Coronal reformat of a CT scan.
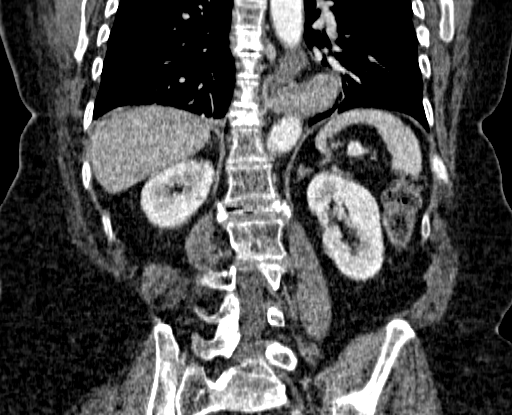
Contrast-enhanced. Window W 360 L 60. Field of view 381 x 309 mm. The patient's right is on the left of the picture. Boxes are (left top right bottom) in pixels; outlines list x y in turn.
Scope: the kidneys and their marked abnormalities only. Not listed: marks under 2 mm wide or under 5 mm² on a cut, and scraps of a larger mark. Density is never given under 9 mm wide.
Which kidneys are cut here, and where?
Right kidney tissue: (139 157 216 234). The left renal parenchyma is at (305 169 386 282).
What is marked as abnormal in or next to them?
No focal abnormality is marked in either kidney on this image.